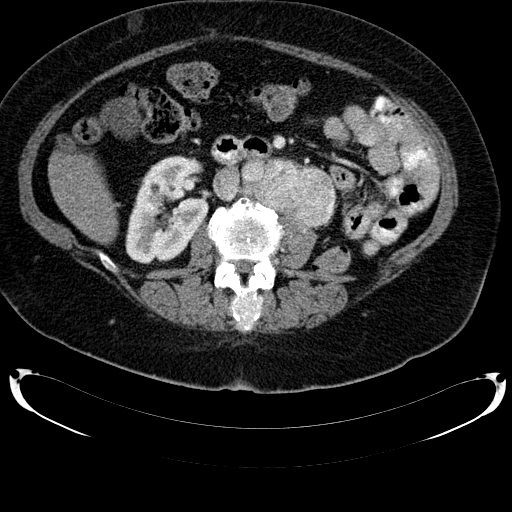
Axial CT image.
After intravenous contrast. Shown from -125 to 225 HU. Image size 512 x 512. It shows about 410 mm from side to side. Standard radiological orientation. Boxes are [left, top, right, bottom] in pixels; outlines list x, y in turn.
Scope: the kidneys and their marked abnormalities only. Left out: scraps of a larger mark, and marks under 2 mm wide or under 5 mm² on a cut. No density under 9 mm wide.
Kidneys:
Right kidney tissue: [125, 156, 209, 264]. There is no left kidney.
Focal abnormality of the right kidney, anterior part, 9 mm, at [150, 181, 161, 194].